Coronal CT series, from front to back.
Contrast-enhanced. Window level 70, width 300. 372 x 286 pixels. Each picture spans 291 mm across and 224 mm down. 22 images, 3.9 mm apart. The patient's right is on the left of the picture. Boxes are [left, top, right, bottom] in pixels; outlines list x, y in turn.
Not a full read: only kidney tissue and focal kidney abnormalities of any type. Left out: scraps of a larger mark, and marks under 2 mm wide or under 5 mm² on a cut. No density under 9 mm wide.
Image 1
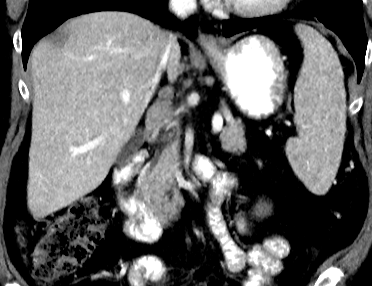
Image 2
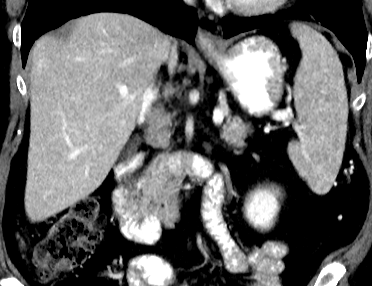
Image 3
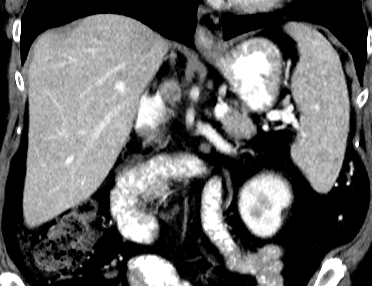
Left kidney: first seen on image 2. Image 3: left kidney [237, 172, 292, 240]. Images 1 to 3: no abnormality recorded.
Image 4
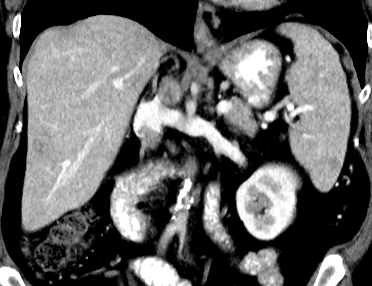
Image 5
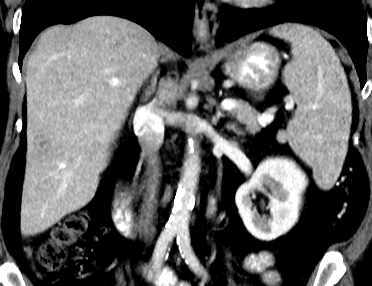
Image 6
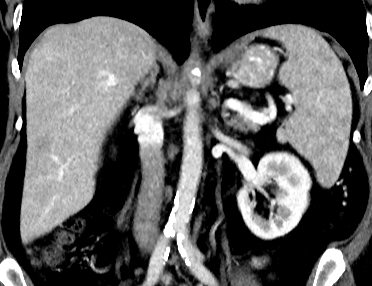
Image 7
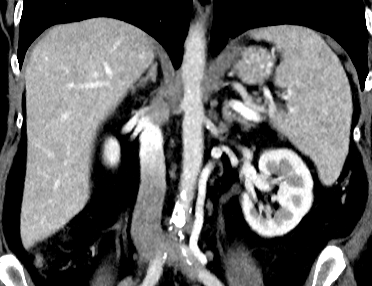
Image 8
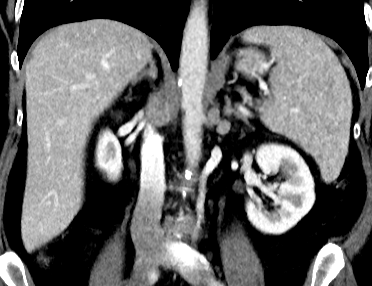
Right kidney: first seen on image 7. Image 7: right kidney [103, 135, 122, 168] and left kidney [239, 147, 315, 239]. No abnormality is marked on images 4 to 8.
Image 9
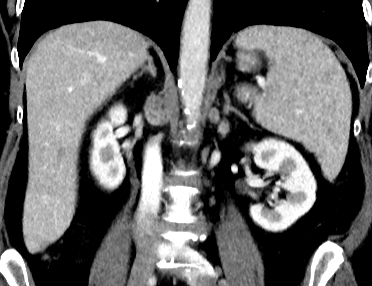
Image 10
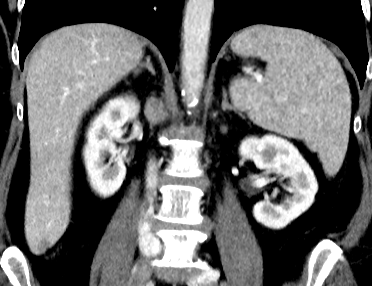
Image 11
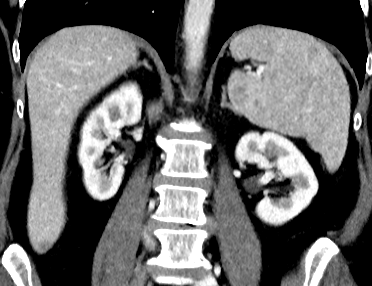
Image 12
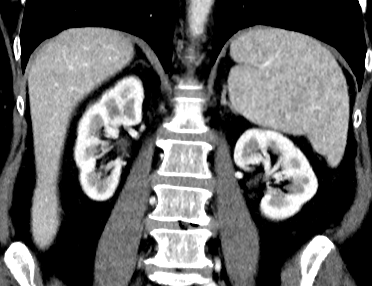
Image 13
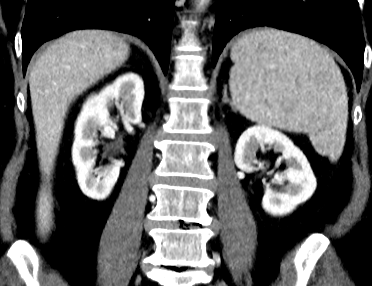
Image 13: right kidney [70, 72, 146, 202] and left kidney [233, 123, 319, 217]. No abnormality is marked on images 9 to 13.
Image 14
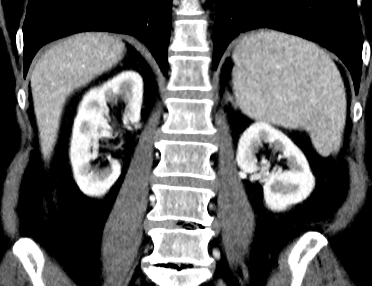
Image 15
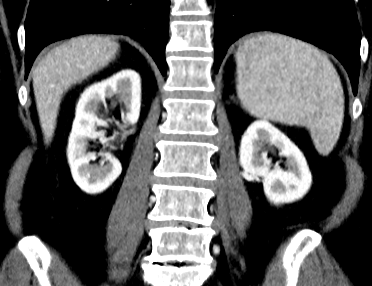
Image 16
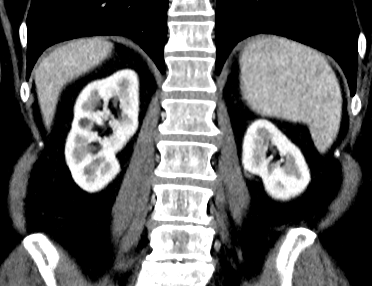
On image 15, right kidney [65, 67, 143, 197] and left kidney [237, 118, 314, 206]. Abnormality of the right kidney, lateral middle third, 7 mm, seen on image 16, [78, 117, 89, 127]. Another abnormality on the right continues beyond image 16.
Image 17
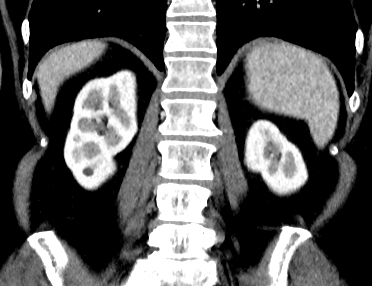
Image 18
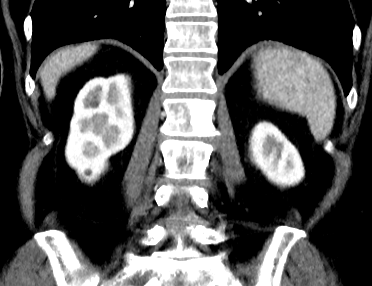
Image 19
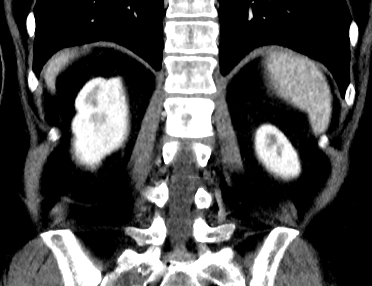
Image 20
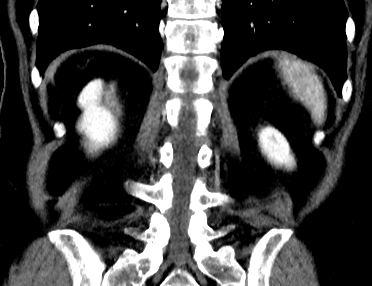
On image 18, right kidney [64, 73, 136, 183] and left kidney [249, 120, 306, 188]. Abnormality of the right kidney, posterolateral lower third, 9 mm, seen from image 16 to 18; on image 17 it is at [82, 166, 95, 177]. Abnormality of the right kidney, posterolateral part, at the junction of the middle third and upper third, 7 mm, on images 18 to 19, widest on image 18 at [89, 99, 100, 109]. Right kidney: last seen on image 20.
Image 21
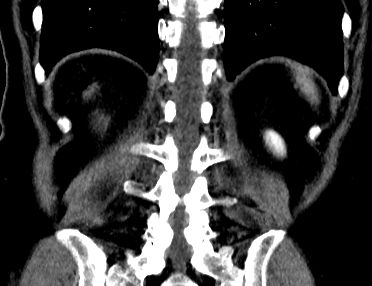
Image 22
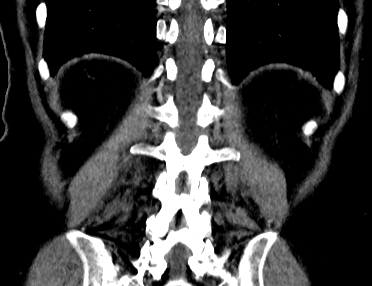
On image 21, left kidney [263, 129, 288, 157]. No abnormality is marked on images 21 to 22. Left kidney: last seen on image 21.
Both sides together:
Right kidney: about 11 cm long, about 120 mL of kidney tissue, three marked abnormalities.
The left kidney measures about 11 cm from pole to pole (tissue volume about 140 mL), with no marked abnormalities.